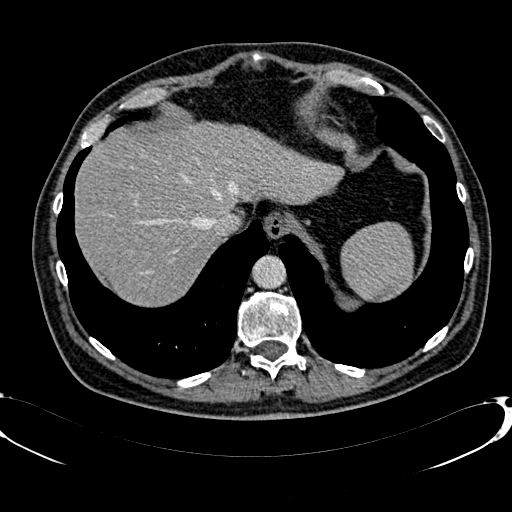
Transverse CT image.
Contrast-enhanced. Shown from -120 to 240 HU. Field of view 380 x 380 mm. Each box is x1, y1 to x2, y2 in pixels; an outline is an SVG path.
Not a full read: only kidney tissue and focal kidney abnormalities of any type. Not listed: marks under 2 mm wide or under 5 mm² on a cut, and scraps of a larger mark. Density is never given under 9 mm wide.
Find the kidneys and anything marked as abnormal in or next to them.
No kidney is on this slice, which lies less than 3 cm above the level of the kidneys.